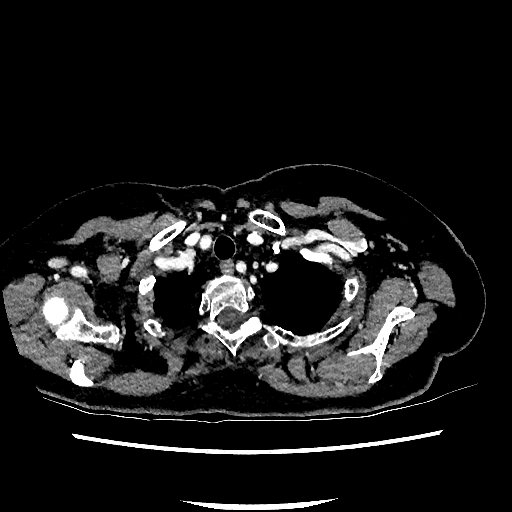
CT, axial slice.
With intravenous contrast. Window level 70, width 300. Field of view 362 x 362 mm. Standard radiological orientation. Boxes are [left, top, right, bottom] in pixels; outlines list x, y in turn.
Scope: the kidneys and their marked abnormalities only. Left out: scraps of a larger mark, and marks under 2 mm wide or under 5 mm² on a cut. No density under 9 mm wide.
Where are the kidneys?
This slice is about 25 cm above the level of the kidneys and shows no kidney.
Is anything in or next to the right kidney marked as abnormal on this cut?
No.
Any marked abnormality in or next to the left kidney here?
No.